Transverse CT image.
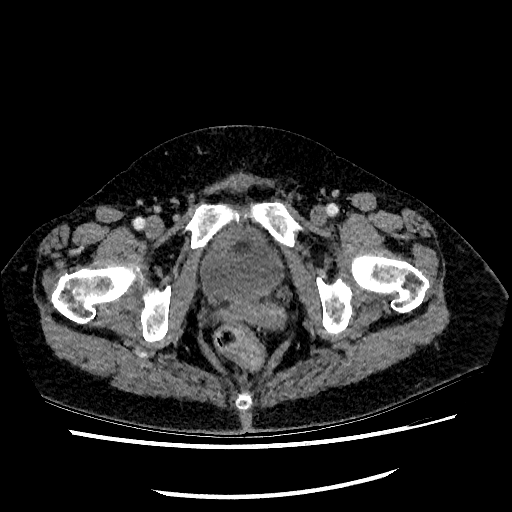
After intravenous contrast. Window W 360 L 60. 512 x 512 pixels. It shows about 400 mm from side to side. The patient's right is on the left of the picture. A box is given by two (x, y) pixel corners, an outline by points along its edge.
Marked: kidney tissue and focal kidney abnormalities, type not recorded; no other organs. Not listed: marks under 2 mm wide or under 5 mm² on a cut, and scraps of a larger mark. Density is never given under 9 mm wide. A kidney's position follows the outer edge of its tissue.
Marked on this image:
No kidney is on this slice, which lies roughly 15 cm below the level of the kidneys.